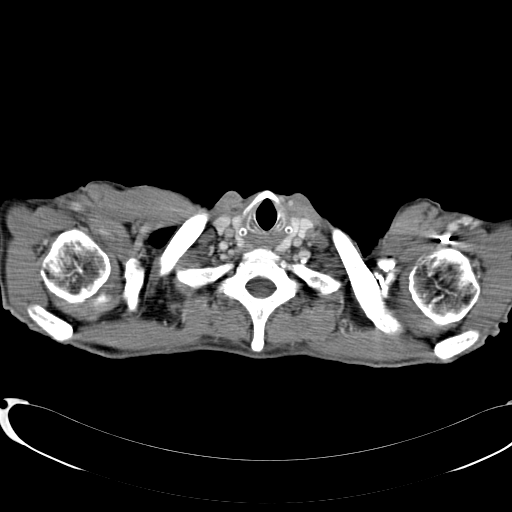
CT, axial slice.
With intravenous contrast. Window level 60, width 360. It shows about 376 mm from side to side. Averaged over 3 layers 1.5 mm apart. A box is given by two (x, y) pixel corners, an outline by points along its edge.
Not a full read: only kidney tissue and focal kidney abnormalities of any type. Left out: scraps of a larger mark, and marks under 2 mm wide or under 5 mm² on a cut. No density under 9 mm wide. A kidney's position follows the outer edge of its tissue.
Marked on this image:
No kidney is on this slice, which lies roughly 27 cm above the level of the kidneys.